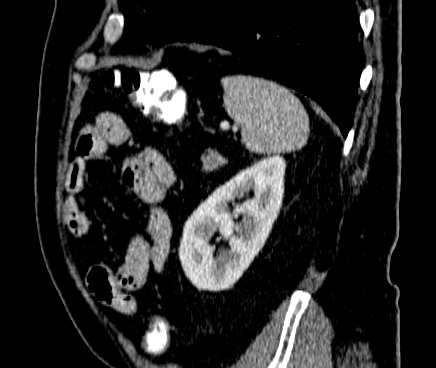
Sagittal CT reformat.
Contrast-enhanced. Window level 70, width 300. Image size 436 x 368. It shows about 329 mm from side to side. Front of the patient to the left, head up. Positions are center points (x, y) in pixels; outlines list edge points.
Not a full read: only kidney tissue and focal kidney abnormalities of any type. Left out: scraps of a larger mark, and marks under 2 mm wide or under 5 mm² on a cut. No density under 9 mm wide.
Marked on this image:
Left kidney tissue: outline (270, 155) (281, 155) (286, 161) (285, 191) (284, 198) (282, 200) (280, 214) (266, 240) (265, 245) (244, 272) (244, 274) (228, 290) (222, 290) (219, 292) (212, 292) (209, 290) (197, 290) (185, 274) (181, 266) (179, 257) (180, 241) (183, 235) (184, 225) (187, 219) (200, 203) (215, 189) (226, 183) (239, 171) (246, 167) (249, 167) (261, 159) (265, 159).
The left kidney shows no marked focal abnormality here.